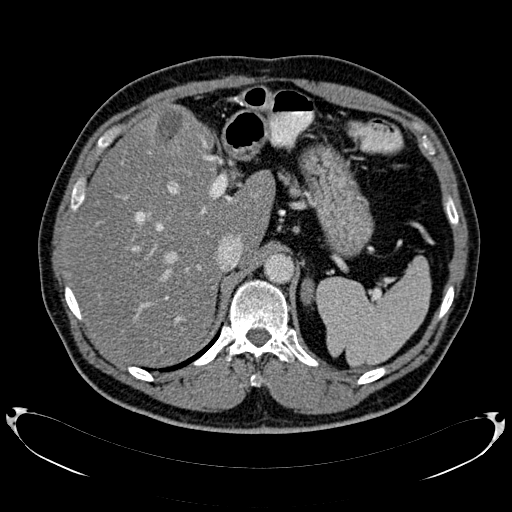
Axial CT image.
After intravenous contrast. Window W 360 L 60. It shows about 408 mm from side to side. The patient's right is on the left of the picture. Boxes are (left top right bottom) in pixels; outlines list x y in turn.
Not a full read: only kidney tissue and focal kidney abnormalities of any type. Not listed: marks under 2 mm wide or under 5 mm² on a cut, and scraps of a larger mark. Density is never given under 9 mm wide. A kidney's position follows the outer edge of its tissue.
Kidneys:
No kidney is on this slice, which lies roughly 3 cm above the level of the kidneys.